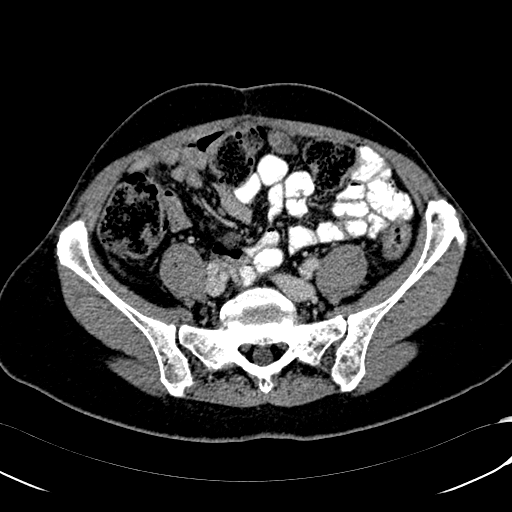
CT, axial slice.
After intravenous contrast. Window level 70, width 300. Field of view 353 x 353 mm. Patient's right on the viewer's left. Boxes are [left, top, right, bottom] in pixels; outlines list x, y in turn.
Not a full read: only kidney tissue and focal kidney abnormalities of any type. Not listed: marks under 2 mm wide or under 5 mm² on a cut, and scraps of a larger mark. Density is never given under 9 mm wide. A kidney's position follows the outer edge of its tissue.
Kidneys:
No kidney is on this slice, which lies about 6 cm below the level of the kidneys.